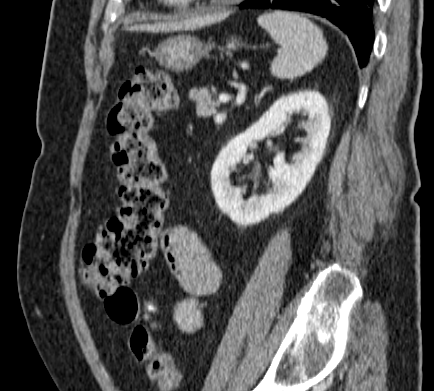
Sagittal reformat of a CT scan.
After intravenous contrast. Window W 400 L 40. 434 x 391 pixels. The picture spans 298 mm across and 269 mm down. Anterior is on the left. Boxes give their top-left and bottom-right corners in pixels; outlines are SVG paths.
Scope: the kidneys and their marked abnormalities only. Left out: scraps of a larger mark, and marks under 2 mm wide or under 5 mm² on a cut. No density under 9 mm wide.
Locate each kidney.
Left kidney tissue: outline M303 89H311L315 92H318L327 99L329 112L331 116V127L328 134V140L325 145L324 155L305 188L290 205L284 207L274 214H270L266 218L260 220L251 227H242L229 218L216 203L210 181L211 170L215 157L220 149L227 145L229 140L236 137L257 122L279 98H282L289 94H294Z.
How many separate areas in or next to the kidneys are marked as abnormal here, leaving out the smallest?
None.
The left kidney shows no marked lesion here.